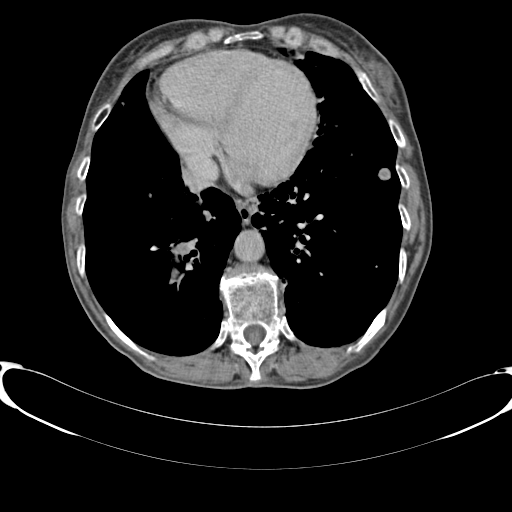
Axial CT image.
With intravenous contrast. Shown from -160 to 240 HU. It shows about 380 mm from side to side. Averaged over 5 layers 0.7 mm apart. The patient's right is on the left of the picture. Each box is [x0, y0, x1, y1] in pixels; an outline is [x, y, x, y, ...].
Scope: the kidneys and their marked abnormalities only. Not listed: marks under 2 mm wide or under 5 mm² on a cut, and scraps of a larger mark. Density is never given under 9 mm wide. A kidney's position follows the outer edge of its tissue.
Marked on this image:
This slice is about 3 cm above the level of the kidneys and shows no kidney.